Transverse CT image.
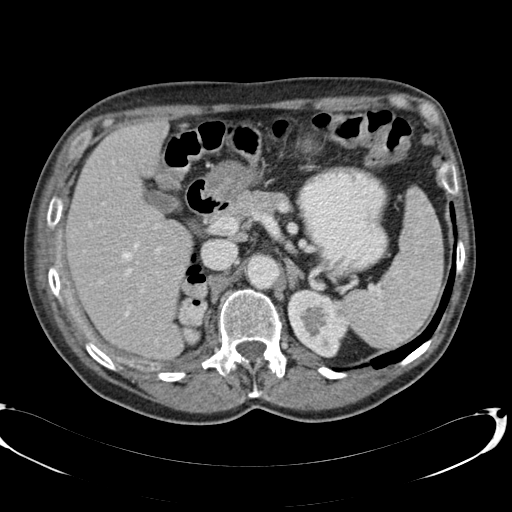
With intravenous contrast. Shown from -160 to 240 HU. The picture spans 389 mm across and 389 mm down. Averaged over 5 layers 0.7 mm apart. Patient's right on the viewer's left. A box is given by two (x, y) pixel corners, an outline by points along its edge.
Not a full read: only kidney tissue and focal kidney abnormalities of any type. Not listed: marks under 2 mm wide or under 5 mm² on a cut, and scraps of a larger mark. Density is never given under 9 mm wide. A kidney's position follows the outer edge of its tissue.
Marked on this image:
The right kidney is not seen on this cut. Left kidney tissue: (286, 289)-(351, 360), cut through its upper third.
The left kidney has a lesion of 6 x 5 mm, lateral part, at (337, 307)-(346, 316).